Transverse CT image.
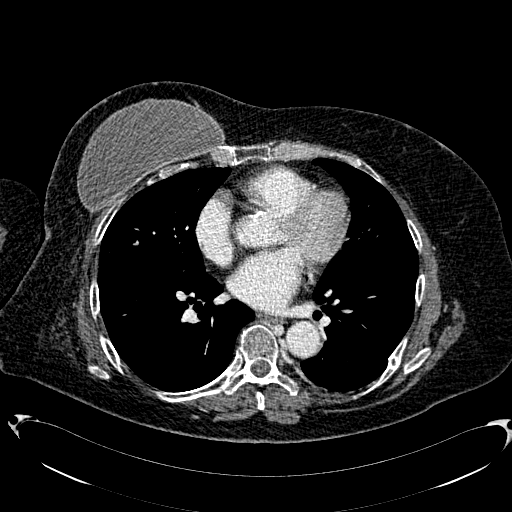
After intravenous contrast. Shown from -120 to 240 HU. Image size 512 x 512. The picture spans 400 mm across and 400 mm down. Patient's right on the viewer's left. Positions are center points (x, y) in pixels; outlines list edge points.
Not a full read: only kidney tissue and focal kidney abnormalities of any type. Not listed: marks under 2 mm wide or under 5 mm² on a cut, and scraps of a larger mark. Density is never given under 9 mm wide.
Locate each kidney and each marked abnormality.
This slice is about 12 cm above the level of the kidneys and shows no kidney.